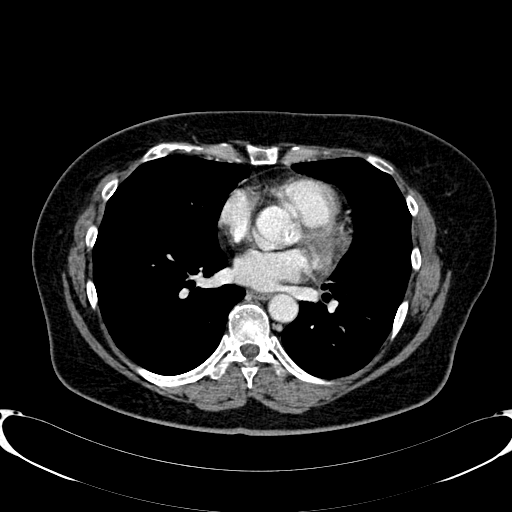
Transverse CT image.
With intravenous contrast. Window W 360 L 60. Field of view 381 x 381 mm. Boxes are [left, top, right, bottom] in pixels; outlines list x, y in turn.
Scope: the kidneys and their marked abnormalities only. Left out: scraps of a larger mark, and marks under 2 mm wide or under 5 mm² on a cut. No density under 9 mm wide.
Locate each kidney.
This slice is about 12 cm above the level of the kidneys and shows no kidney.
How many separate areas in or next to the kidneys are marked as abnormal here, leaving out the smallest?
None.